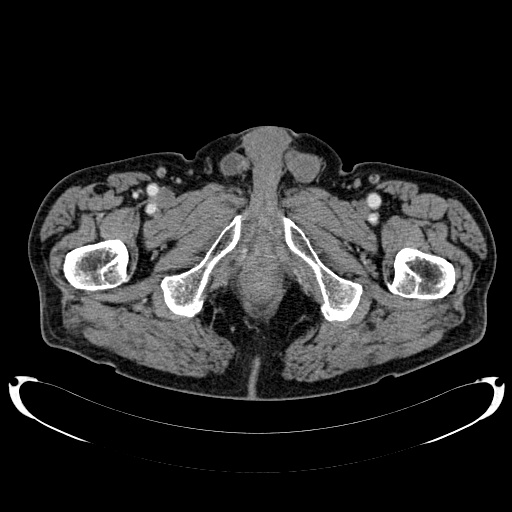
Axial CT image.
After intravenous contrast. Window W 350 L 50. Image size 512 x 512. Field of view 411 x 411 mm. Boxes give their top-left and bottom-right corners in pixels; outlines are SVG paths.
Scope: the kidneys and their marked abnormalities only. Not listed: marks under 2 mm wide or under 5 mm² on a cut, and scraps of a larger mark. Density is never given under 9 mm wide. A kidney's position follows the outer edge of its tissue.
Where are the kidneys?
No kidney is on this slice, which lies roughly 20 cm below the level of the kidneys.
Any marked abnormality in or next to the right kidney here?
No.
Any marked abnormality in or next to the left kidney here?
No.